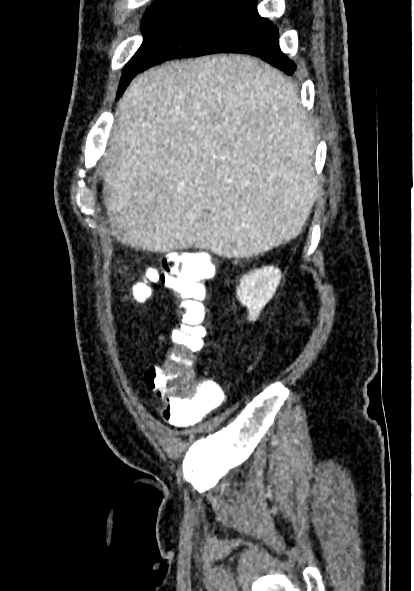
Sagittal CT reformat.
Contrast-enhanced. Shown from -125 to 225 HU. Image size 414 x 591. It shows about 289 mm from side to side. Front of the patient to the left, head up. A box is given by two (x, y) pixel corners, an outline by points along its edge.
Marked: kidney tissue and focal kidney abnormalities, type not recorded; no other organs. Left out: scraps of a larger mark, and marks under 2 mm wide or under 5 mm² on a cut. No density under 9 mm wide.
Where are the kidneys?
The right renal parenchyma is at (236, 264)-(284, 319).
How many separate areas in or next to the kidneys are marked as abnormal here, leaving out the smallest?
None.
The right kidney shows no marked lesion here.